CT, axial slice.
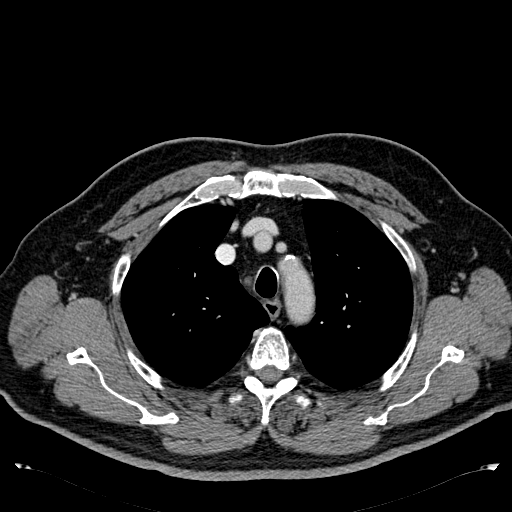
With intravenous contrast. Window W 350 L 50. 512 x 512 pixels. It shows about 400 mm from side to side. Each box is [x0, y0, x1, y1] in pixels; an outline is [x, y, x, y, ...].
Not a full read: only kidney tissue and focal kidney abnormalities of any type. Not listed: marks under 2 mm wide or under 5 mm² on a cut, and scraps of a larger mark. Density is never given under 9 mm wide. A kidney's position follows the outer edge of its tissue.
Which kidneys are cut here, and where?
The slice lies above the level of the kidneys, by about 21 cm; no kidney tissue is cut.
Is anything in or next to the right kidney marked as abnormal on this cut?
No.
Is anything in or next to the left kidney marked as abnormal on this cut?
No.